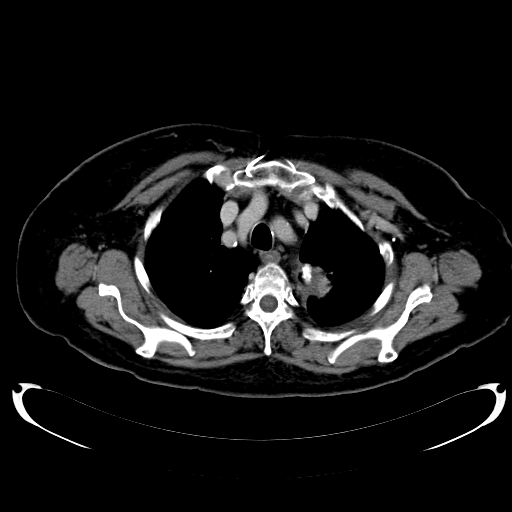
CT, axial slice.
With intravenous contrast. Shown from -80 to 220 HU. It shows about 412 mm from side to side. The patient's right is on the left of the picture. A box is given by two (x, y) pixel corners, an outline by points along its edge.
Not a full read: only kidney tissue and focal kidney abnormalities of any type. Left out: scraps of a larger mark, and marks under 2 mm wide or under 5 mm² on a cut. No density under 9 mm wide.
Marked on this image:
The slice lies above the level of the kidneys, by about 21 cm; no kidney tissue is cut.